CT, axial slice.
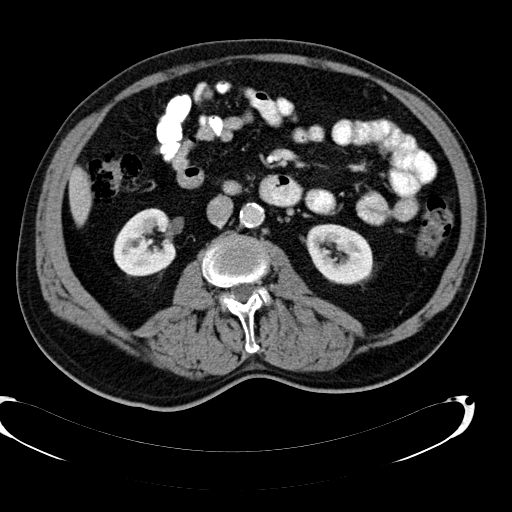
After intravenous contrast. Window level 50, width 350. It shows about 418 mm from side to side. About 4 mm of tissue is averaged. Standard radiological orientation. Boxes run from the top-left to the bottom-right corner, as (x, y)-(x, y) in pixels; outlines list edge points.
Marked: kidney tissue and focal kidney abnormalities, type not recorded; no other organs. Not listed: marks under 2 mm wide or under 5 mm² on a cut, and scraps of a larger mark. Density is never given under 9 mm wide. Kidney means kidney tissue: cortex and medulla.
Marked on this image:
The right renal parenchyma is at (112, 206)-(177, 278). The left renal parenchyma is at (305, 222)-(374, 286).
0.7 x 0.6 cm focal abnormality of the right kidney, at (130, 239)-(141, 249).
The left kidney shows no marked focal abnormality here.